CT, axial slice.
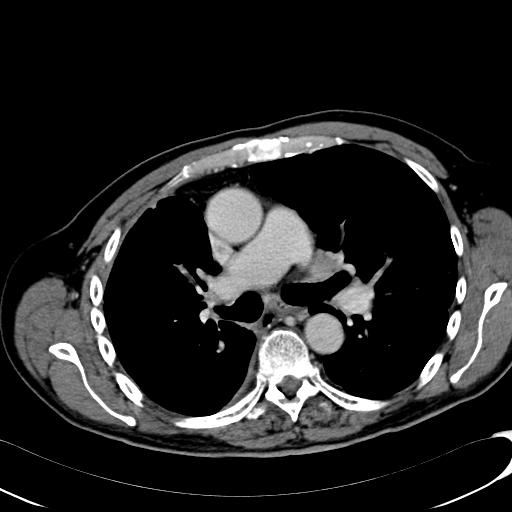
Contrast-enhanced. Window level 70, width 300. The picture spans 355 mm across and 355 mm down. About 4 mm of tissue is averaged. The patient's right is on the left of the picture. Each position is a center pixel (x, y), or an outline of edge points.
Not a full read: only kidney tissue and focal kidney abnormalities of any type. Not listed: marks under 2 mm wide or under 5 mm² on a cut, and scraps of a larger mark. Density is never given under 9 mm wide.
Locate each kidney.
This slice is roughly 15 cm above the level of the kidneys and shows no kidney.
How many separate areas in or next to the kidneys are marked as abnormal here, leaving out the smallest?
None.